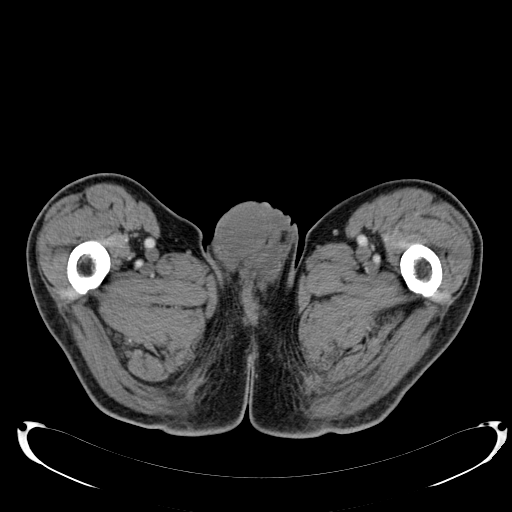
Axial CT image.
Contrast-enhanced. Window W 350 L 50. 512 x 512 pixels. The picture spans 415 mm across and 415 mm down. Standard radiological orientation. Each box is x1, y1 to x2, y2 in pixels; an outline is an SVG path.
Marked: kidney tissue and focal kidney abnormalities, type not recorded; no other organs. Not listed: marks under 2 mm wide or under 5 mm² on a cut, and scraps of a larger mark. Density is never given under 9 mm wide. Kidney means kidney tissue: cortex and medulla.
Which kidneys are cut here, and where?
This slice is roughly 26 cm below the level of the kidneys and shows no kidney.
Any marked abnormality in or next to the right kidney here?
No.
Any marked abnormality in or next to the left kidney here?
No.